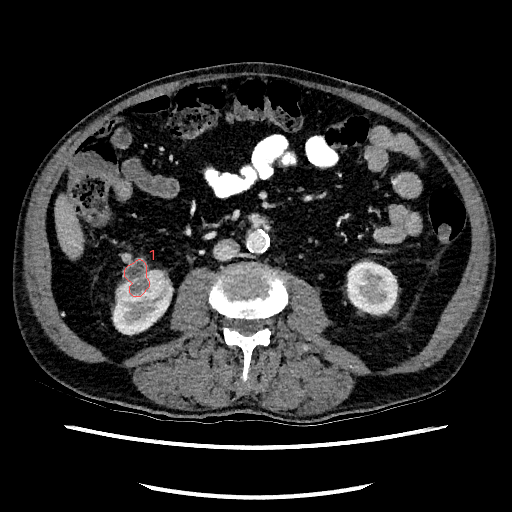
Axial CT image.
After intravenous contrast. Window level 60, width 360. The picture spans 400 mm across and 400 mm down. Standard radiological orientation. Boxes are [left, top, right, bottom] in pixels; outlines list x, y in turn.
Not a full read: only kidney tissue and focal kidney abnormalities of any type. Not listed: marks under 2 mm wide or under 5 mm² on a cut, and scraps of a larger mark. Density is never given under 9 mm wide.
Right kidney tissue: outline [136, 259, 139, 260, 129, 267, 126, 271, 126, 276, 134, 282, 131, 287, 131, 292, 134, 295, 140, 295, 148, 286, 148, 282, 145, 279, 145, 266, 152, 270, 162, 270, 166, 273, 173, 286, 173, 295, 169, 307, 165, 313, 150, 328, 137, 334, 124, 334, 120, 332, 114, 325, 113, 308, 115, 304, 115, 295, 121, 283, 124, 280, 124, 278, 122, 276, 122, 269, 126, 264, 133, 262], at the level of its lower pole. The left renal parenchyma is at [345, 259, 400, 317]; the slice crosses its lower pole.
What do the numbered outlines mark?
1. The right kidney has a lesion of 2.7 x 1.9 cm, anterior part, attenuation near 40 HU, lower than the kidney tissue beside it (about 140 HU).